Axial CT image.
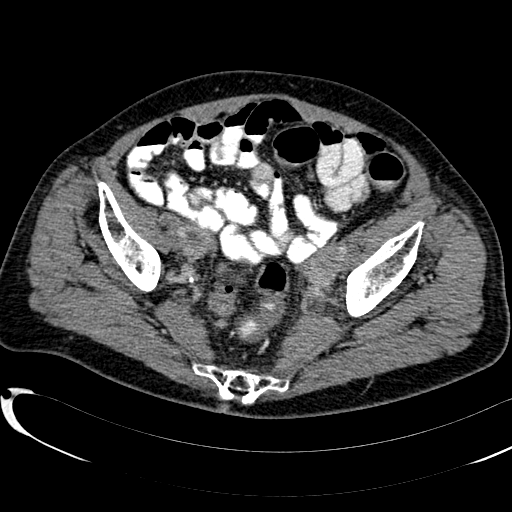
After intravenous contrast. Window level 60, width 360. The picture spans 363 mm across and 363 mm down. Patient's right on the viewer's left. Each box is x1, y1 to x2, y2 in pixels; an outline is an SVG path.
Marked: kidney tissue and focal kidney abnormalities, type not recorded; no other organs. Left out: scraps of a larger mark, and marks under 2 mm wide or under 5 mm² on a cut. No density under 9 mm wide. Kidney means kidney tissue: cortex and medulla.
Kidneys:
No kidney is on this slice, which lies roughly 8 cm below the level of the kidneys.